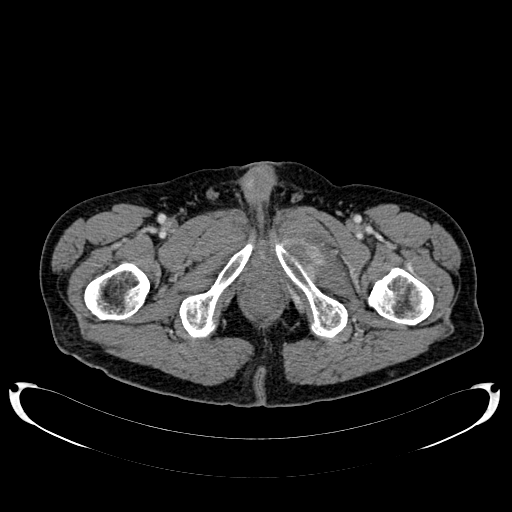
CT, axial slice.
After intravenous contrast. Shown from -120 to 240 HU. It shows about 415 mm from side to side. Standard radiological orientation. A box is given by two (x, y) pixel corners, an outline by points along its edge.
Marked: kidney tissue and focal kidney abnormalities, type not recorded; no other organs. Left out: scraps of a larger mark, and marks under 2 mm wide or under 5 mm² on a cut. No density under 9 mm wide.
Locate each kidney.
The slice lies below the level of the kidneys, by roughly 23 cm; no kidney tissue is cut.
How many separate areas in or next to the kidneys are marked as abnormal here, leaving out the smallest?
None.